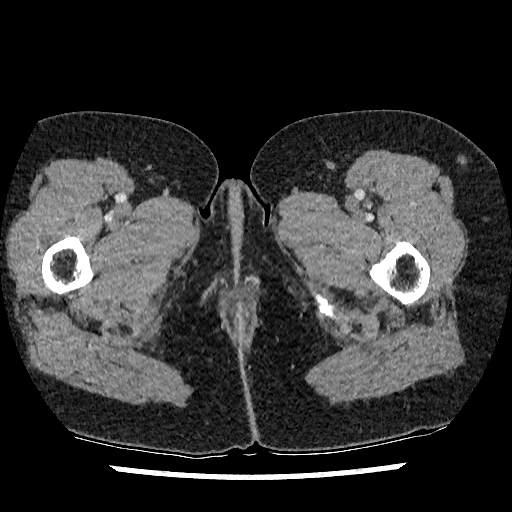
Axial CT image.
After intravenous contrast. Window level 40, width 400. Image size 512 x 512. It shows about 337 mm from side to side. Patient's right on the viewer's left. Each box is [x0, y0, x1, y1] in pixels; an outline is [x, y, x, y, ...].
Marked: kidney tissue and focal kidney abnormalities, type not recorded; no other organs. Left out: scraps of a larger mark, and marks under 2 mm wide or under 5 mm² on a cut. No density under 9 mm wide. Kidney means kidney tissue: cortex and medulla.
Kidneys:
This slice is about 25 cm below the level of the kidneys and shows no kidney.